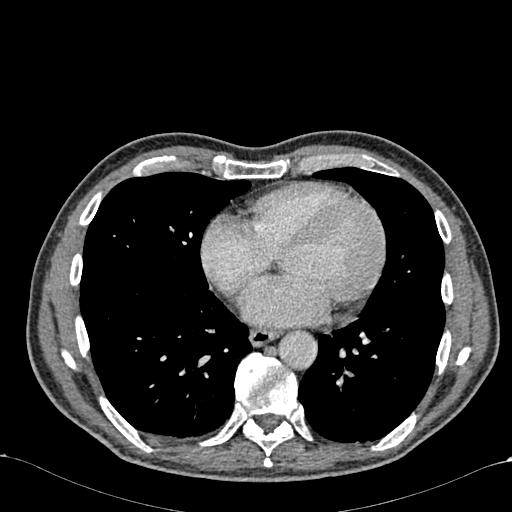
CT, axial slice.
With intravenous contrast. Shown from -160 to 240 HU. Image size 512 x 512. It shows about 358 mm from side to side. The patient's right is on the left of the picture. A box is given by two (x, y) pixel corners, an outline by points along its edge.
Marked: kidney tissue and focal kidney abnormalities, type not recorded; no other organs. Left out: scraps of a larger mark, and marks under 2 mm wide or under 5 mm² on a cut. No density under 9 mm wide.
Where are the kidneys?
No kidney is on this slice, which lies about 10 cm above the level of the kidney.
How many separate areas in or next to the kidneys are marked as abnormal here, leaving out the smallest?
None.